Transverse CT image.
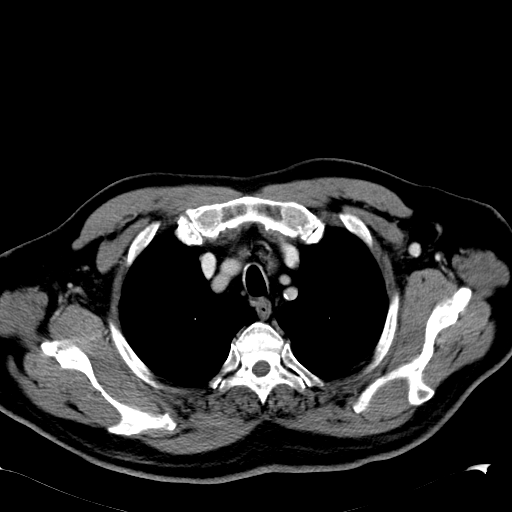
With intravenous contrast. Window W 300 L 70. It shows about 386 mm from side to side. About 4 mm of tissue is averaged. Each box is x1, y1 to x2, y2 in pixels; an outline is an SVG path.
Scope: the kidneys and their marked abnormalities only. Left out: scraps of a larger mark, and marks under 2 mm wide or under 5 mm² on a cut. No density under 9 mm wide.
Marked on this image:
This slice is about 27 cm above the level of the kidney and shows no kidney.